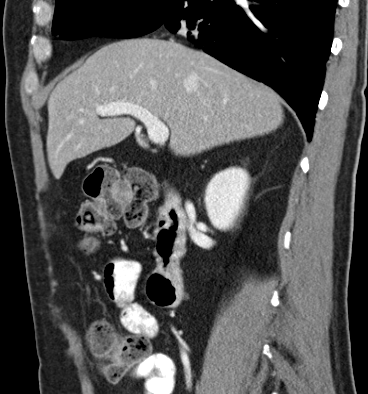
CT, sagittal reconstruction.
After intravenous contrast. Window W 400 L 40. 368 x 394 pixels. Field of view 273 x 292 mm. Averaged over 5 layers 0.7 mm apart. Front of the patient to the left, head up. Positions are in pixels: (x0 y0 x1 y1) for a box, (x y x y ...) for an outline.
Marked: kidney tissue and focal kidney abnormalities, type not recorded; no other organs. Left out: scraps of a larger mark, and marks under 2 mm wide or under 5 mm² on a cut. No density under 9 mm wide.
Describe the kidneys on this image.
The right renal parenchyma is at (203 164 252 232).
No lesion is recorded in the right kidney on this cut.